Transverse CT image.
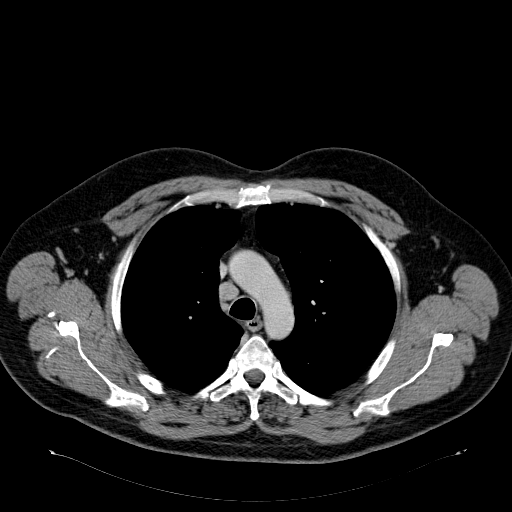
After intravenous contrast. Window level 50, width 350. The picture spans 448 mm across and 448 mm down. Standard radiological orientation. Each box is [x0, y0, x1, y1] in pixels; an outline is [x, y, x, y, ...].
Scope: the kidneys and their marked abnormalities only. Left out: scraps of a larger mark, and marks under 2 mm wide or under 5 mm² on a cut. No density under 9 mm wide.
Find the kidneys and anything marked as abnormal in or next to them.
This slice is about 21 cm above the level of the kidneys and shows no kidney.